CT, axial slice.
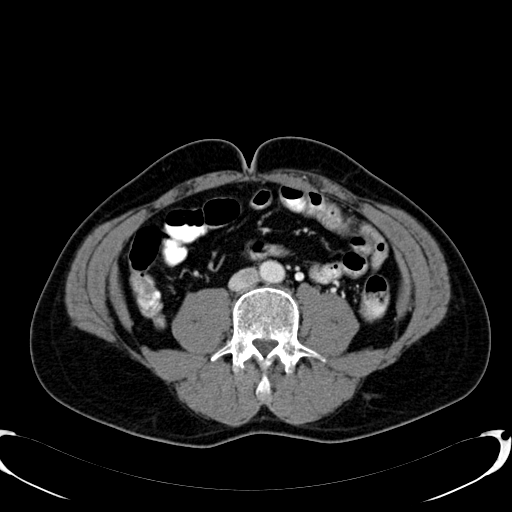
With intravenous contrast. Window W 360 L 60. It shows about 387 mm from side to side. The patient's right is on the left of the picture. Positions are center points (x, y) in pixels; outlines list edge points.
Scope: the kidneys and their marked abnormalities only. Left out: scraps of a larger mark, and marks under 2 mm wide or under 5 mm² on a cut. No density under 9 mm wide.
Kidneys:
No kidney is on this slice, which lies roughly 5 cm below the level of the kidney.